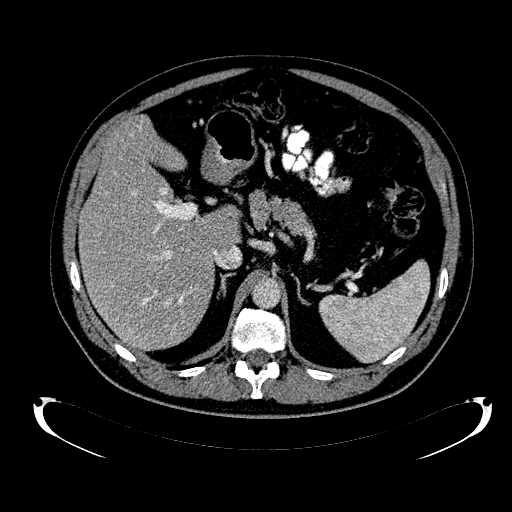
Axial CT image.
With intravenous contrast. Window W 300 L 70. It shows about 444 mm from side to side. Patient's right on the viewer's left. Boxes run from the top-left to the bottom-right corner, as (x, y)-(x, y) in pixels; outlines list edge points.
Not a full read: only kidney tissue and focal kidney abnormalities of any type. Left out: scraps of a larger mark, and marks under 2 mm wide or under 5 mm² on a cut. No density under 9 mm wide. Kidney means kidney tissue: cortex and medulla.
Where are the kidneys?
The slice lies above the level of the kidneys, by less than 3 cm; no kidney tissue is cut.
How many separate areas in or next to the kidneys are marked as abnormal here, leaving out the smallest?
None.